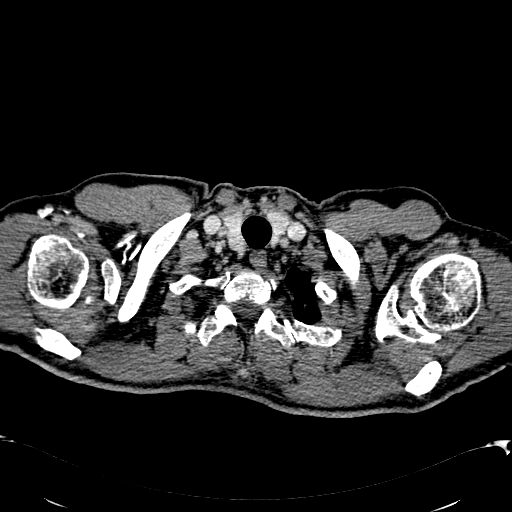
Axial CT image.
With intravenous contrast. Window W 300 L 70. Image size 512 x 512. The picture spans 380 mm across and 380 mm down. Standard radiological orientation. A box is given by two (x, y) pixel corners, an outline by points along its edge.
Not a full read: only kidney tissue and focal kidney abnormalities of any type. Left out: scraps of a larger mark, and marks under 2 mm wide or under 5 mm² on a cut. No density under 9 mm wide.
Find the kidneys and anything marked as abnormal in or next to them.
The slice lies above the level of the kidneys, by roughly 25 cm; no kidney tissue is cut.